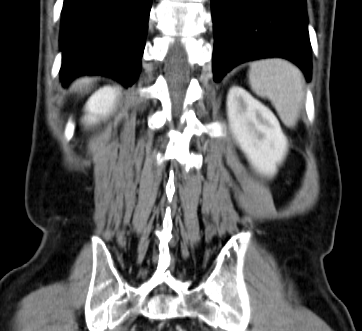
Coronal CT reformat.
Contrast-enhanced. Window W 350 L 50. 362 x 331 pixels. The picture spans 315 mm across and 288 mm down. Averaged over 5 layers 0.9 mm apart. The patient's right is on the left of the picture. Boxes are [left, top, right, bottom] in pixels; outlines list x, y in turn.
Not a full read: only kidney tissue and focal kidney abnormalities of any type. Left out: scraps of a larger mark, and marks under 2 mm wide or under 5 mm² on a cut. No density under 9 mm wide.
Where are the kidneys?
Right kidney [80, 84, 121, 128]. Left kidney [224, 83, 290, 181].
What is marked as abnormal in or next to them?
No focal abnormality is marked in either kidney on this image.